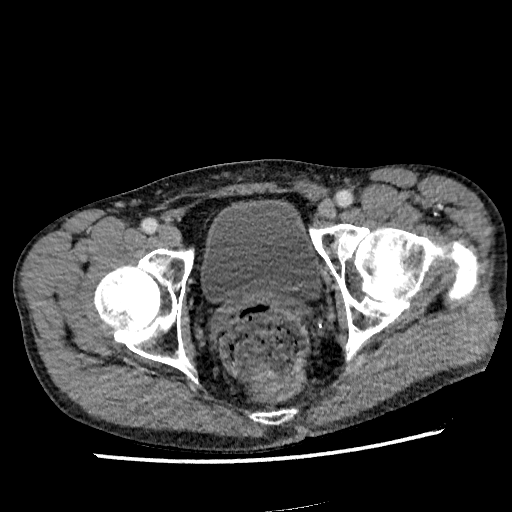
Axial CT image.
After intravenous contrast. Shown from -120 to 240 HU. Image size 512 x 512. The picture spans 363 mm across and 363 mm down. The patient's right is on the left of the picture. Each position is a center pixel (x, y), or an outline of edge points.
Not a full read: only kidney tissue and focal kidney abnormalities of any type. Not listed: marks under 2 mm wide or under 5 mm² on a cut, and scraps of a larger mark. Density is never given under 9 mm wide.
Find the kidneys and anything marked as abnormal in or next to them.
The slice lies below the level of the kidneys, by roughly 14 cm; no kidney tissue is cut.